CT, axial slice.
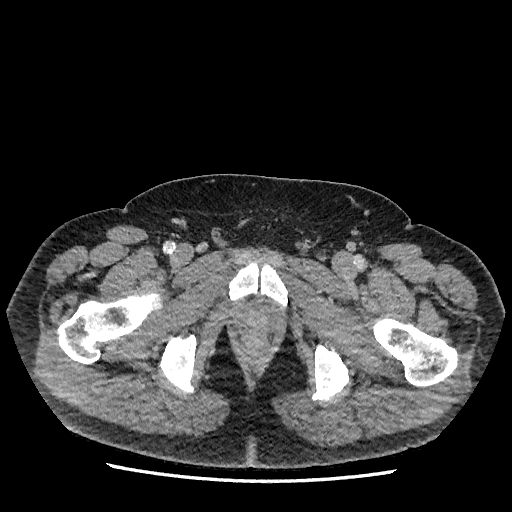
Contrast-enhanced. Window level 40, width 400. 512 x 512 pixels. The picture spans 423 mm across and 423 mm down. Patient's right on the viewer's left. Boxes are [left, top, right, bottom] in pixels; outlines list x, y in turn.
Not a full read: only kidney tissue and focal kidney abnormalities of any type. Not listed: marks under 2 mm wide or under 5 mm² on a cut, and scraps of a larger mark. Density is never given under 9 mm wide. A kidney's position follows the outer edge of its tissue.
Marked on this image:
The slice lies below the level of the kidneys, by about 17 cm; no kidney tissue is cut.